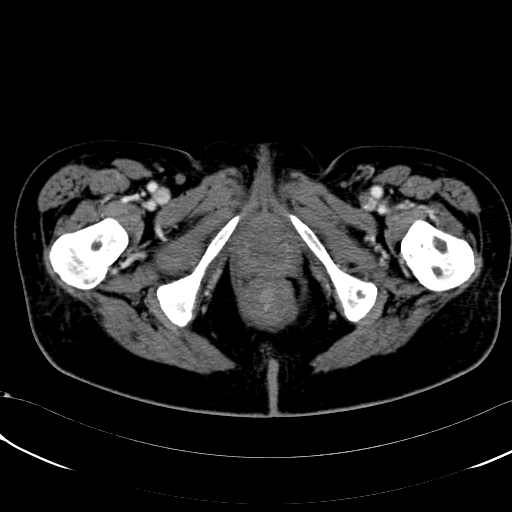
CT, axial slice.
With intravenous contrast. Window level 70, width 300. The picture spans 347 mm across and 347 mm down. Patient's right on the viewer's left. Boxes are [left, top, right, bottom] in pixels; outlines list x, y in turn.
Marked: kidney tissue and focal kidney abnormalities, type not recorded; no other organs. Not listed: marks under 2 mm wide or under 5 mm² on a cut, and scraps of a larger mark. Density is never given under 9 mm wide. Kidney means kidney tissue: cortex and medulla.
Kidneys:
This slice is roughly 18 cm below the level of the kidneys and shows no kidney.